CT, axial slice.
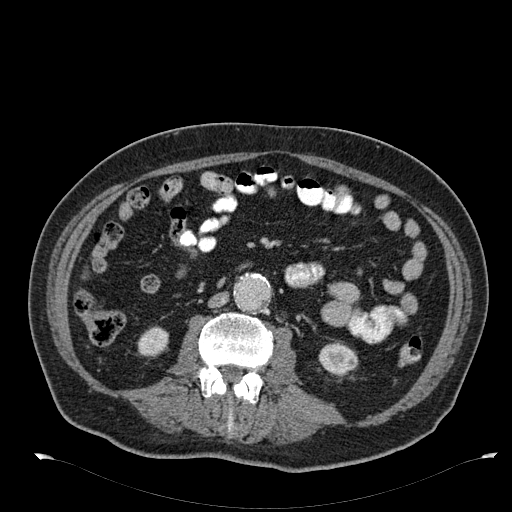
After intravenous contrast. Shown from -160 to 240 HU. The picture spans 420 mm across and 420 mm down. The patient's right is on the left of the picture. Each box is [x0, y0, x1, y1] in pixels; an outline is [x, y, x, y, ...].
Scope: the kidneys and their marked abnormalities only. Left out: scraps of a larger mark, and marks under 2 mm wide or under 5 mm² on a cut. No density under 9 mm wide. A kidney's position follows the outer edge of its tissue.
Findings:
Right kidney tissue: outline [152, 327, 161, 327, 165, 329, 168, 333, 168, 343, 166, 349, 161, 352, 160, 354, 154, 357, 141, 355, 139, 352, 139, 347, 138, 346, 140, 336, 146, 330, 148, 330]; the slice crosses its lower third. Left kidney tissue: outline [332, 343, 340, 343, 350, 347, 352, 350, 356, 352, 358, 357, 357, 368, 354, 371, 345, 375, 344, 377, 336, 377, 335, 375, 329, 373, 326, 369, 324, 369, 321, 363, 319, 362, 319, 352, 325, 345], cut through its lower third.
5 mm focal abnormality of the left kidney, lateral part, at [347, 358, 355, 366].
No focal abnormality is marked in the right kidney on this image.